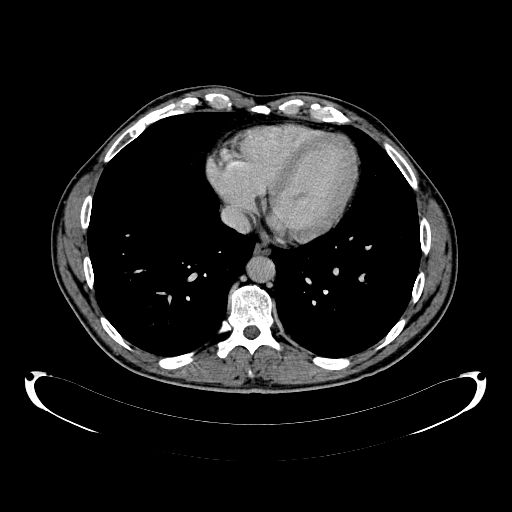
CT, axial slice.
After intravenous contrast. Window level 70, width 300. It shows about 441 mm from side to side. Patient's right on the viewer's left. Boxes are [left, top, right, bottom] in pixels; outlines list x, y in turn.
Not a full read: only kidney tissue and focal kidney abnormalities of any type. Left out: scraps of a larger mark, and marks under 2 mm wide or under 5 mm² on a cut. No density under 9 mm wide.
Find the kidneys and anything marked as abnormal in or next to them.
The slice lies above the level of the kidneys, by roughly 8 cm; no kidney tissue is cut.